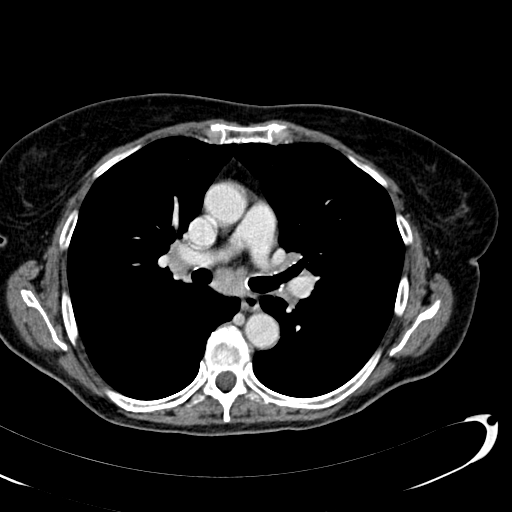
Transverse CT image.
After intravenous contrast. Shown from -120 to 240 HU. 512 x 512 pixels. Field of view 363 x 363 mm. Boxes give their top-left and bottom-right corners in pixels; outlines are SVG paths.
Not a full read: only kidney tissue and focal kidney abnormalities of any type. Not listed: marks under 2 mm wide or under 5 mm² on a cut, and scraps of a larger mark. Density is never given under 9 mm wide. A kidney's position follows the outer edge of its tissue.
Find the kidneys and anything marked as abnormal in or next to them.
This slice is roughly 15 cm above the level of the kidneys and shows no kidney.